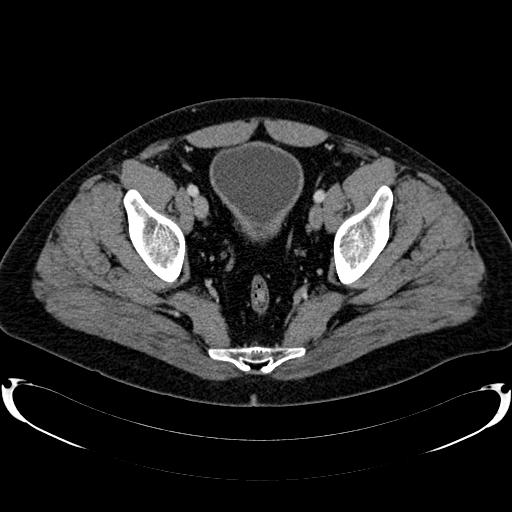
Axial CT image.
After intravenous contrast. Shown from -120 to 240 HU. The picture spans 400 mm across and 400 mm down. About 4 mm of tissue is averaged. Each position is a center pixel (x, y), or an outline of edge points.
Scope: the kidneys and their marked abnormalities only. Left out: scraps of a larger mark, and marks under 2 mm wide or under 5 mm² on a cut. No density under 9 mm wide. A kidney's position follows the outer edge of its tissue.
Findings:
No kidney is on this slice, which lies roughly 15 cm below the level of the kidneys.